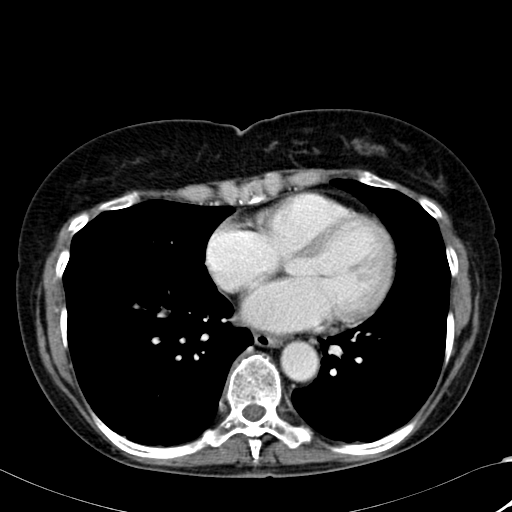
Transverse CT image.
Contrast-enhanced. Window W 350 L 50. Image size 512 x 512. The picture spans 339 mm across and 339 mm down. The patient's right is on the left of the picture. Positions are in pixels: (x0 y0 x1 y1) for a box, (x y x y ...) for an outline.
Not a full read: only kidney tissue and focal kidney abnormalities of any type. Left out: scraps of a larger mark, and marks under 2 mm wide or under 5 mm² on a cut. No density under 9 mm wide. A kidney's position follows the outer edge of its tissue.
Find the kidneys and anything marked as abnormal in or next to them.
This slice is about 9 cm above the level of the kidney and shows no kidney.